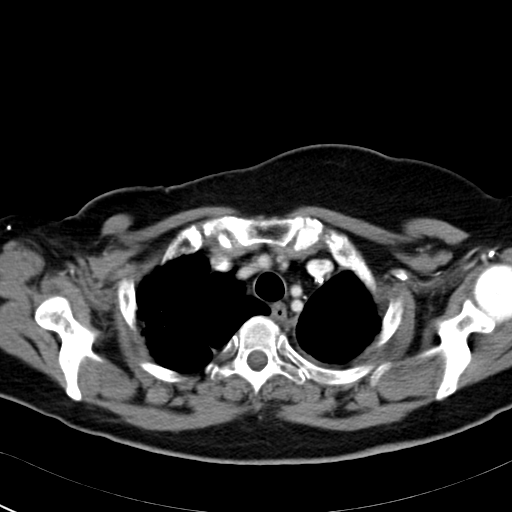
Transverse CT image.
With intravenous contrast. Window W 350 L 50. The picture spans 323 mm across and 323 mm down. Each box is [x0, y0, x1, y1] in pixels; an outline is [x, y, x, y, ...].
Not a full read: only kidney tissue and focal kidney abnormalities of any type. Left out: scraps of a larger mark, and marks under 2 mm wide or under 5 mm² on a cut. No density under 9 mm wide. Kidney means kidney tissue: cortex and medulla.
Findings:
The slice lies above the level of the kidneys, by roughly 23 cm; no kidney tissue is cut.